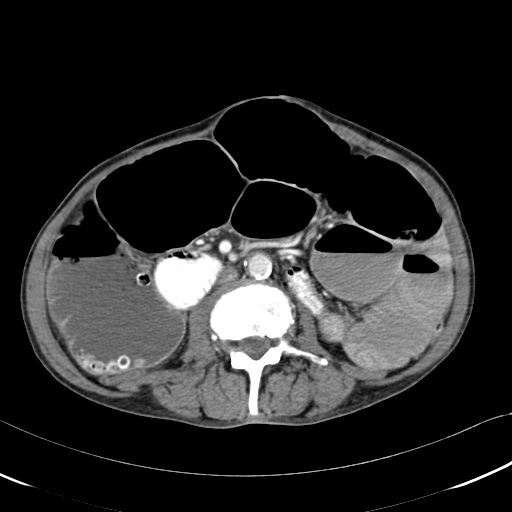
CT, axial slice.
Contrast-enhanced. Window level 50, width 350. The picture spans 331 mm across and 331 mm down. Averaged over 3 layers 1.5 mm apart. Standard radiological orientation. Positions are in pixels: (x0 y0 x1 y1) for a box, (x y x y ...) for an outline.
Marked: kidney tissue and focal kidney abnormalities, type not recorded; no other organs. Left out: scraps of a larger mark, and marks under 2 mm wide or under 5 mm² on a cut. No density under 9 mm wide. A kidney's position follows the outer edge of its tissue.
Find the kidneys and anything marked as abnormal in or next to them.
This slice is less than 3 cm below the level of the kidneys and shows no kidney.